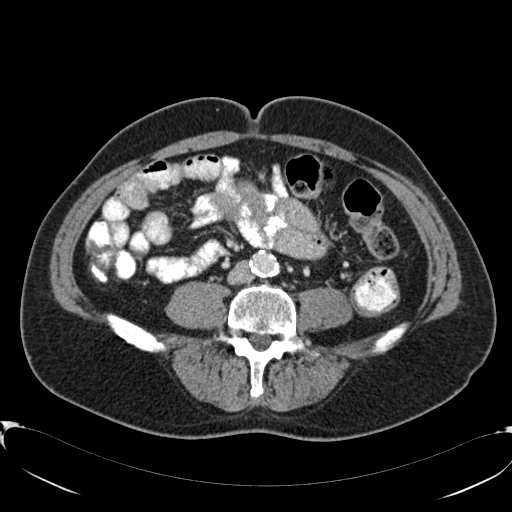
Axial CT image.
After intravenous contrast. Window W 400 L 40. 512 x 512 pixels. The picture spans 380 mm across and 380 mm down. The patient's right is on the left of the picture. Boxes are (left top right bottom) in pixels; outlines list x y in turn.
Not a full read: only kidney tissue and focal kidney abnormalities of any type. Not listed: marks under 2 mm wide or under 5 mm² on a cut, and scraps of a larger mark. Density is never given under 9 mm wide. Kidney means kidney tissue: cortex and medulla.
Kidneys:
This slice is roughly 3 cm below the level of the kidney and shows no kidney.